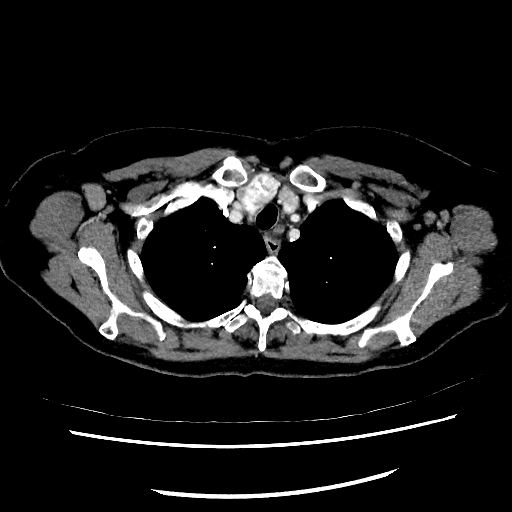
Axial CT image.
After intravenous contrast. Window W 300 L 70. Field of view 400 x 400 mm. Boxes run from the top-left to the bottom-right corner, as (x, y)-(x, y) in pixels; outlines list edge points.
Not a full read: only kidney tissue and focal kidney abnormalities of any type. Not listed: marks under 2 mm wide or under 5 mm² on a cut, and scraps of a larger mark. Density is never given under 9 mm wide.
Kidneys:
The slice lies above the level of the kidneys, by about 21 cm; no kidney tissue is cut.